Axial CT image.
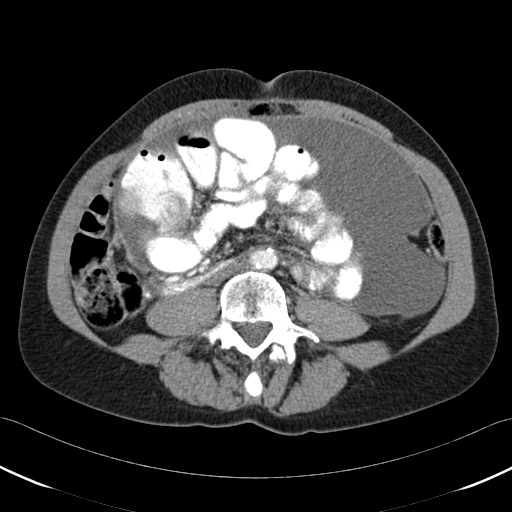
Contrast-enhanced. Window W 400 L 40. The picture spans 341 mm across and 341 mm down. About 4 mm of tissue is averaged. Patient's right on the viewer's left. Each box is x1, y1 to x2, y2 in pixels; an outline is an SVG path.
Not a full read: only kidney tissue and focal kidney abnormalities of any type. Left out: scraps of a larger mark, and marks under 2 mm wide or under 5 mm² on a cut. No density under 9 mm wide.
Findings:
No kidney is on this slice, which lies roughly 3 cm below the level of the kidneys.